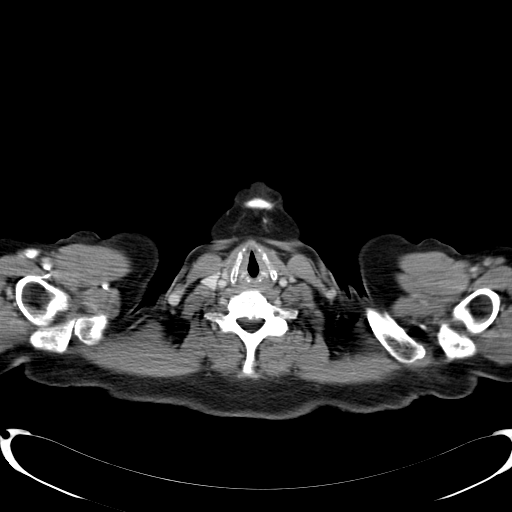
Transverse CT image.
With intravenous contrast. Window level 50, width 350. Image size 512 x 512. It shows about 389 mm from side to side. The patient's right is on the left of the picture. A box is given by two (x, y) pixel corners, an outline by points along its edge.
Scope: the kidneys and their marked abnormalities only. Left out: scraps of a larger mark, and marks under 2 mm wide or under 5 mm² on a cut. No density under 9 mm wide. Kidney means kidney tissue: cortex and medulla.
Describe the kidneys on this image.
This slice is roughly 27 cm above the level of the kidneys and shows no kidney.